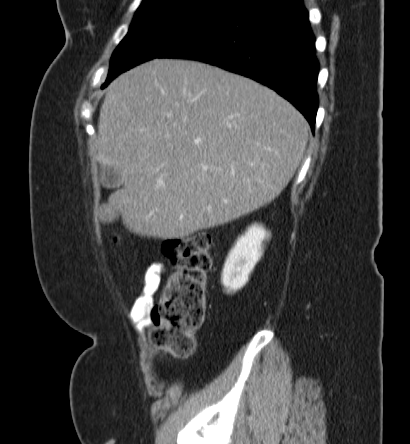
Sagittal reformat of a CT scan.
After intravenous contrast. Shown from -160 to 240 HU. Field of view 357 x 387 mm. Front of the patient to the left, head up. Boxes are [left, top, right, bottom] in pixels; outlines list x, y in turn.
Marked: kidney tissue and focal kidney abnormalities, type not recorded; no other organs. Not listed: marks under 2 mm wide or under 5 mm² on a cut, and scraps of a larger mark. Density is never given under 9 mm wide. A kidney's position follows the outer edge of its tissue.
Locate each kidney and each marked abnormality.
Right kidney tissue: outline [255, 225, 262, 226, 266, 232, 266, 237, 262, 244, 262, 254, 259, 257, 246, 283, 235, 291, 227, 291, 223, 285, 223, 270, 228, 254, 235, 245, 236, 241, 251, 226].